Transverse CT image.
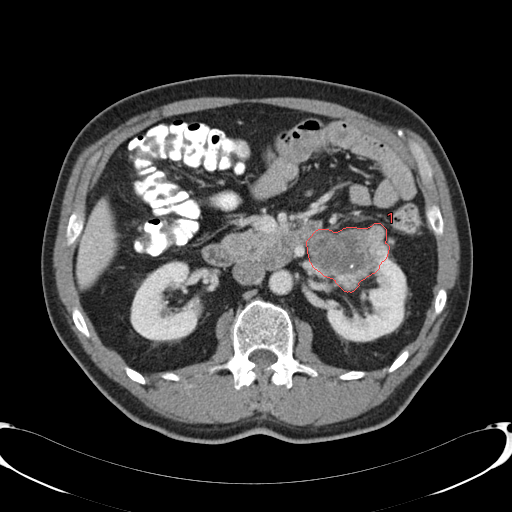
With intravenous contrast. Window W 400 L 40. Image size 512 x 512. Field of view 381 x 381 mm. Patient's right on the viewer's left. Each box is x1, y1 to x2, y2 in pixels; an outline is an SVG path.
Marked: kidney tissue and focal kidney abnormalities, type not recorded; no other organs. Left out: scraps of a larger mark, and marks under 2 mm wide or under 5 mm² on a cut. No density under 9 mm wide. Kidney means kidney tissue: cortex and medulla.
Right kidney tissue: x1=129 y1=260 x2=202 y2=342, cut through its middle third. Left kidney tissue: outline M386 255L389 260L404 272L407 278L405 315L401 324L395 331L374 341H352L343 338L334 330L328 321L326 315L327 309H343V312L349 318H352L356 315L362 317H369L373 312V306L369 300L368 292L370 290H374L378 286L377 277L373 272L378 268V265L385 258Z; the slice crosses its middle third.
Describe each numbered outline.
1. Focal lesion of the left kidney, anteromedial part, 60 by 50 mm, average density 60 HU, lower than the kidney tissue beside it (about 150 HU).